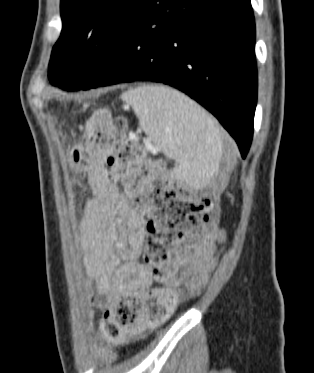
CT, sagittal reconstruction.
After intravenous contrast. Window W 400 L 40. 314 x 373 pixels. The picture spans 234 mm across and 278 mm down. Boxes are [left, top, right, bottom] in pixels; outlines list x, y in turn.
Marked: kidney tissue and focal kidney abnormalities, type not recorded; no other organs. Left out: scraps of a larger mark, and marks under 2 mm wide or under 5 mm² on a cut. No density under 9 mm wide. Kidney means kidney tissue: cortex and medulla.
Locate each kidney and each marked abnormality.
On the left, this cut meets only the focal abnormality; it joins the kidney tissue on other slices.
3.0 x 0.8 cm focal abnormality of the left kidney, at [185, 231, 227, 243]. 4.0 x 1.9 cm focal abnormality of the left kidney, outline [223, 141, 231, 141, 232, 144, 235, 145, 234, 148, 237, 152, 236, 157, 237, 167, 236, 169, 232, 171, 233, 173, 229, 177, 231, 181, 228, 186, 223, 189, 224, 193, 216, 194, 213, 190, 216, 189, 206, 187, 206, 182, 210, 180, 210, 178, 213, 176, 213, 174, 219, 168, 219, 161, 223, 154, 222, 151]; attenuation near 65 HU.
Impression: two separate marked areas on this image; the largest, on the left, measures 4.0 x 1.9 cm.